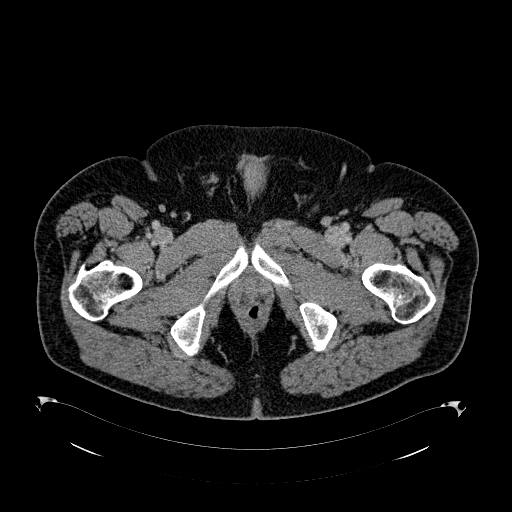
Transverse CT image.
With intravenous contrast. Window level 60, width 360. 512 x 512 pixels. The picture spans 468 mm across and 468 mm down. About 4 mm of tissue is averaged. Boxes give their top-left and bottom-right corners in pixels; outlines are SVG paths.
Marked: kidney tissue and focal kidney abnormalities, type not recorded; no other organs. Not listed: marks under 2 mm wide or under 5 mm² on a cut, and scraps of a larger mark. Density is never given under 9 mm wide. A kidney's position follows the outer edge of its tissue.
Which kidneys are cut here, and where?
The slice lies below the level of the kidneys, by roughly 25 cm; no kidney tissue is cut.
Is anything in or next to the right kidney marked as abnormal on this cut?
No.
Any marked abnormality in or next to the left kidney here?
No.